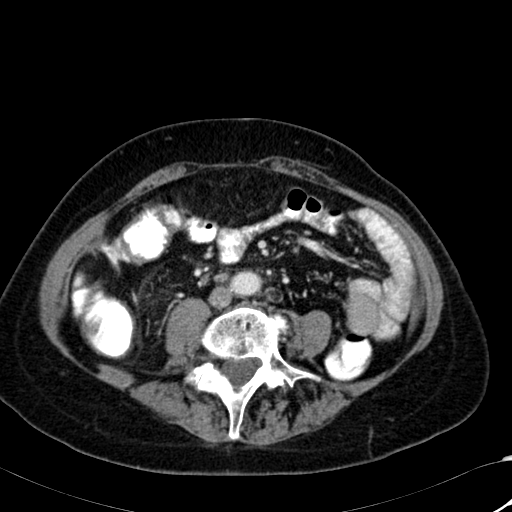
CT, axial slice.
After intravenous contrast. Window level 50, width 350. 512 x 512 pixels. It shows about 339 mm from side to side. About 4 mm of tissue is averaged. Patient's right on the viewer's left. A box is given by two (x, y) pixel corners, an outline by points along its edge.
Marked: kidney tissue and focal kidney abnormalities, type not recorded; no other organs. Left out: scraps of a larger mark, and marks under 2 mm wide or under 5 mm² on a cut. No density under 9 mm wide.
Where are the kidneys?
No kidney is on this slice, which lies less than 3 cm below the level of the kidney.
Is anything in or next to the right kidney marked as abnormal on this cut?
No.
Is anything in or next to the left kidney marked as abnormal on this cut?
No.